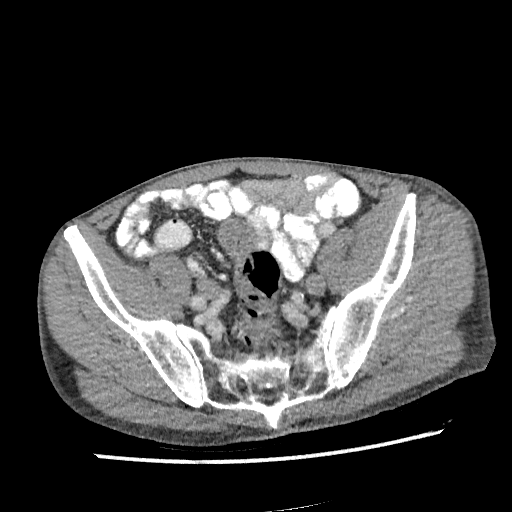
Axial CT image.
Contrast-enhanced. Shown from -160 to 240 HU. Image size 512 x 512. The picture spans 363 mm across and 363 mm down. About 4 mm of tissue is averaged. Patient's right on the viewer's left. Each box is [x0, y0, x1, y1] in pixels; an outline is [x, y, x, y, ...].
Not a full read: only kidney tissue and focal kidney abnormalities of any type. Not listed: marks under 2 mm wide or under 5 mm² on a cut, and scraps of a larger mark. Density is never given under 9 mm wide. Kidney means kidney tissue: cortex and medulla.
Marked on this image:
The slice lies below the level of the kidneys, by roughly 8 cm; no kidney tissue is cut.